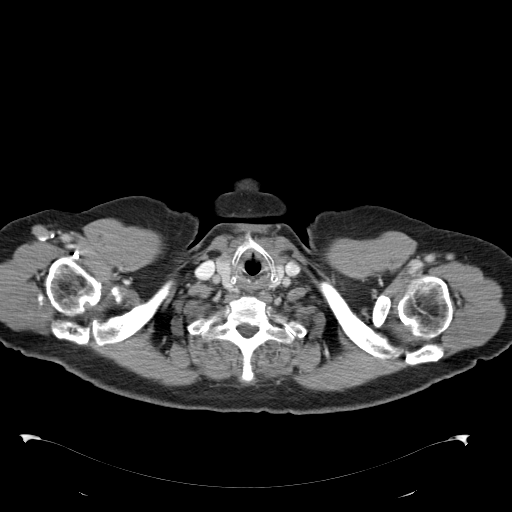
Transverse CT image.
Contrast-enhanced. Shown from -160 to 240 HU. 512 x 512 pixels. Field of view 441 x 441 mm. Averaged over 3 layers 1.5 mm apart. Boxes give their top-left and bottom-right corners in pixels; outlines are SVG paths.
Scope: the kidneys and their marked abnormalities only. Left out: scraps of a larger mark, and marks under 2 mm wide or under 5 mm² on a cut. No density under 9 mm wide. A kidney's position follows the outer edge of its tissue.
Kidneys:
This slice is about 25 cm above the level of the kidneys and shows no kidney.